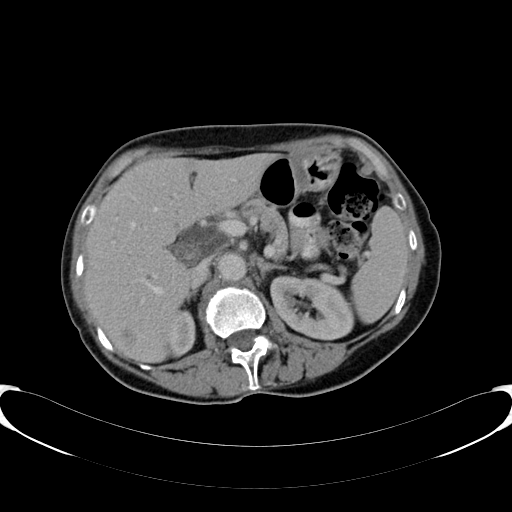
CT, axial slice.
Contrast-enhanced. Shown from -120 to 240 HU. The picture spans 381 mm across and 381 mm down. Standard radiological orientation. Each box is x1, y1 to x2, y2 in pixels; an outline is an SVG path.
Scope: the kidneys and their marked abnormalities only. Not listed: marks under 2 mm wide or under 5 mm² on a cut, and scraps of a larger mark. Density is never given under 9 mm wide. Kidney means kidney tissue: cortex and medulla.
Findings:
The right renal parenchyma is at x1=165 y1=309 x2=197 y2=360, at the level of its upper third. Left kidney tissue: x1=268 y1=274 x2=355 y2=342.
No focal abnormality is marked in either kidney on this image.